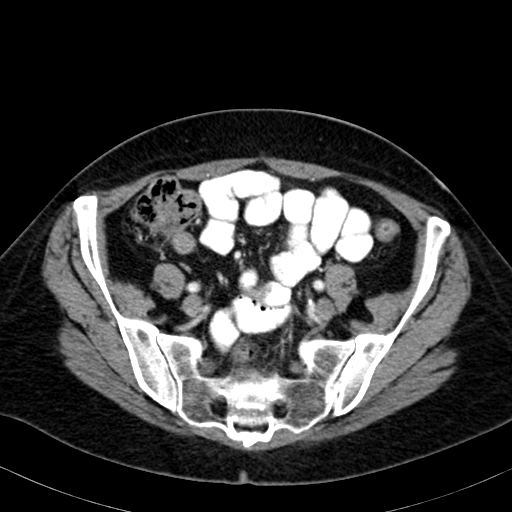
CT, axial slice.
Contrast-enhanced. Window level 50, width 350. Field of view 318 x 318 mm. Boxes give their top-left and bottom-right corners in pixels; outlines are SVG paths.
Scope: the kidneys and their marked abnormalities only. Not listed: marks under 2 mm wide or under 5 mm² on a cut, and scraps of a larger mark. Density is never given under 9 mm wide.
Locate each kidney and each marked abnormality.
This slice is roughly 10 cm below the level of the kidneys and shows no kidney.